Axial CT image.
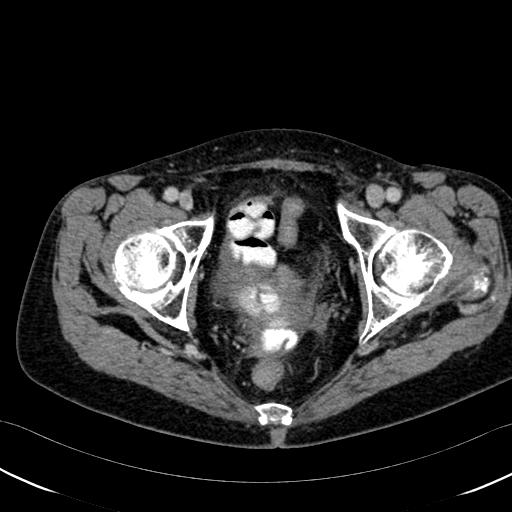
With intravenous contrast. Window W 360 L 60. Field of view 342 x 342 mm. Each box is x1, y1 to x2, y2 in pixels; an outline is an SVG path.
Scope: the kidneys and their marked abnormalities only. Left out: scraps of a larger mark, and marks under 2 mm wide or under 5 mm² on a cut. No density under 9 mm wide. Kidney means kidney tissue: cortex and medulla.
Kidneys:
This slice is roughly 13 cm below the level of the kidneys and shows no kidney.